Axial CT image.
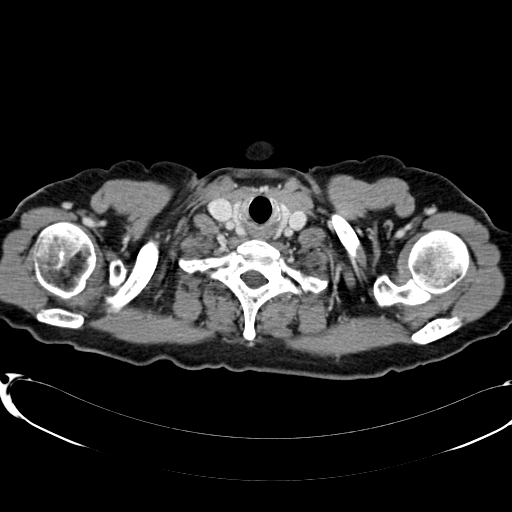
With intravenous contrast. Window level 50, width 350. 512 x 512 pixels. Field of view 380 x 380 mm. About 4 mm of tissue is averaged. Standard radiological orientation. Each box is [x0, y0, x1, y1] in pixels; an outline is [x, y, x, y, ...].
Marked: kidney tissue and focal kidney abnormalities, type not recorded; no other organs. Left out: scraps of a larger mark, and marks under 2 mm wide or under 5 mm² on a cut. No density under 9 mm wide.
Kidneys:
No kidney is on this slice, which lies roughly 30 cm above the level of the kidneys.